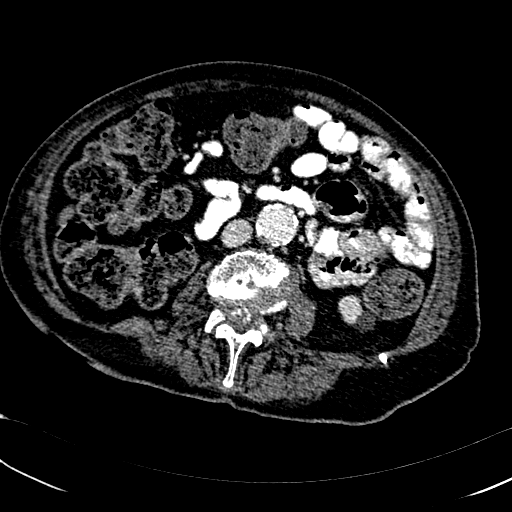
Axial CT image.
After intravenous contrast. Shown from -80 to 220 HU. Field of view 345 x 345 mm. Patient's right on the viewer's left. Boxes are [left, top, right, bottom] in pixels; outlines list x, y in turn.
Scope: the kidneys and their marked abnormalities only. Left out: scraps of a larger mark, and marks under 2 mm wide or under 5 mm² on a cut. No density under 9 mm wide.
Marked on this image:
The right kidney is not seen on this cut. Left kidney [337, 294, 365, 325], at the level of its lower third.
16 by 14 mm focal abnormality of the left kidney, posterolateral part, at [353, 310, 377, 334]; attenuation near 5 HU, close to water in density, lower than the kidney tissue beside it (about 140 HU).